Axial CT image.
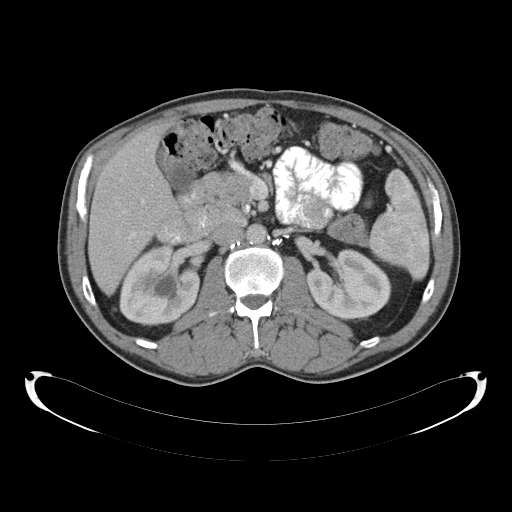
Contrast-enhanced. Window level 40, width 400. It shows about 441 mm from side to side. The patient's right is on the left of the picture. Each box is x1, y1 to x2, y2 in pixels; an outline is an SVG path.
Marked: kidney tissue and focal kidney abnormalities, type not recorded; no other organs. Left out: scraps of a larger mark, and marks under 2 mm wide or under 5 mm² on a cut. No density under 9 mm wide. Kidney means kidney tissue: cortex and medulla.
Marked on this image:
Right kidney tissue: outline M161 246H172V258L171 256L170 268L168 269L165 275L161 276L163 277L160 278L156 287L154 288V295L162 297H172L175 293L176 280L178 279V277L187 269L193 268L200 277V286L199 290L197 291L195 302L192 307L186 312H184L178 319L174 320L173 322L158 324H142L132 322L123 315L120 307L121 291L125 276L127 275L132 265L143 254L151 250L152 248Z. Left kidney tissue: outline M345 250L358 252L372 260L388 276L390 282V296L387 304L374 315L367 318L341 319L332 316L330 313L320 308L313 300L311 295L308 282V274L313 268L319 267L321 271H323L331 277L332 281L335 284L342 283V281L338 273V255L341 251Z, at the level of its mid portion.
No focal abnormality is marked in either kidney on this image.